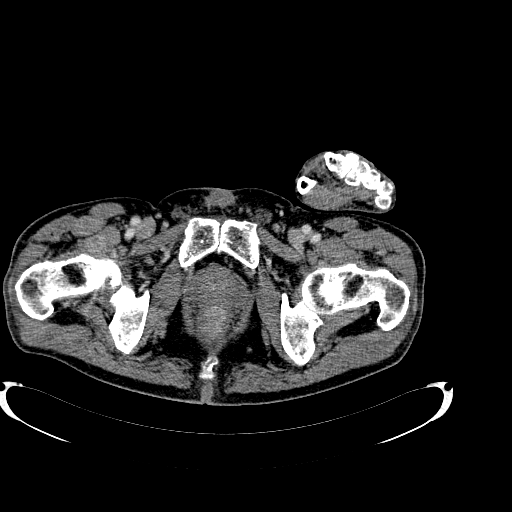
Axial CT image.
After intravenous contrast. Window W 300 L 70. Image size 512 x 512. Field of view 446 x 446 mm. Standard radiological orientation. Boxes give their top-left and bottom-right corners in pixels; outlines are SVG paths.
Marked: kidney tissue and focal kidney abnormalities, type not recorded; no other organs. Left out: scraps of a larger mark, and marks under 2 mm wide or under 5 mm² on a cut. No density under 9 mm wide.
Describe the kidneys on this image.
The slice lies below the level of the kidneys, by about 18 cm; no kidney tissue is cut.